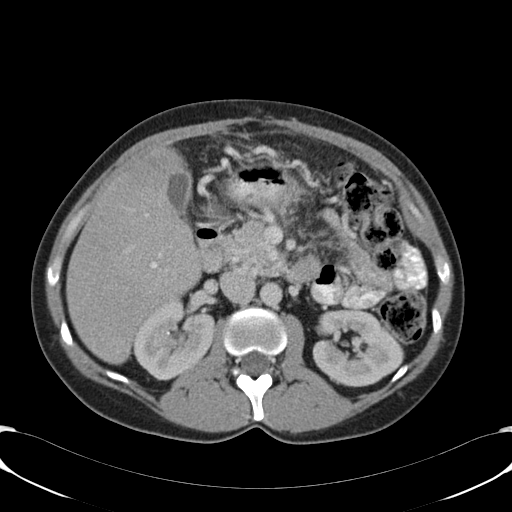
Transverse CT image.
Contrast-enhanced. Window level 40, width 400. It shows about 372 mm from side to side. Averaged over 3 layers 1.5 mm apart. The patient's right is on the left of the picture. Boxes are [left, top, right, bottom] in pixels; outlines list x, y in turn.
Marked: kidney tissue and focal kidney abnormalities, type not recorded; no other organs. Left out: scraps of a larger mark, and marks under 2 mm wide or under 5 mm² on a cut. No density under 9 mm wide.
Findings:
Right kidney tissue: outline [173, 300, 178, 300, 183, 304, 183, 318, 177, 324, 177, 325, 179, 332, 182, 331, 184, 326, 185, 337, 186, 339, 187, 317, 190, 315, 210, 315, 213, 317, 215, 322, 215, 330, 213, 335, 213, 342, 207, 353, 192, 368, 170, 380, 160, 380, 155, 379, 156, 378, 148, 373, 140, 364, 134, 349, 134, 340, 136, 339, 140, 326, 147, 316, 157, 309, 159, 306]. Left kidney tissue: outline [343, 310, 368, 312, 375, 316, 381, 325, 392, 335, 402, 350, 403, 360, 400, 365, 388, 375, 373, 383, 370, 383, 369, 386, 342, 385, 337, 381, 333, 380, 325, 373, 314, 359, 313, 347, 314, 348, 318, 343, 325, 341, 334, 342, 337, 348, 350, 355, 352, 358, 359, 358, 364, 355, 365, 340, 359, 334, 356, 334, 356, 331, 345, 328, 339, 328, 337, 332, 329, 333, 323, 332, 321, 328, 321, 318, 323, 315, 328, 312].
No focal abnormality is marked in either kidney on this image.